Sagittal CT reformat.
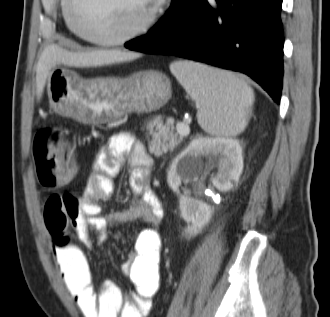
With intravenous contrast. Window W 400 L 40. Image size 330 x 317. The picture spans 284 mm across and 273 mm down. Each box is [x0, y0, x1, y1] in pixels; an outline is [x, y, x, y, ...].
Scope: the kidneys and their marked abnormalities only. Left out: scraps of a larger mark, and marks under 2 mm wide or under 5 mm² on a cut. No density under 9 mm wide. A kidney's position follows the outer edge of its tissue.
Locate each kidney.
Left kidney tissue: outline [200, 136, 231, 137, 241, 141, 244, 147, 244, 164, 239, 181, 238, 182, 232, 179, 230, 182, 234, 186, 230, 192, 222, 193, 215, 188, 212, 183, 212, 178, 216, 174, 219, 162, 222, 159, 221, 157, 215, 155, 207, 155, 202, 157, 197, 153, 188, 153, 179, 160, 176, 169, 178, 174, 182, 178, 181, 185, 179, 187, 181, 191, 184, 194, 187, 194, 191, 197, 195, 197, 196, 200, 205, 202, 209, 204, 211, 207, 217, 209, 212, 221, 195, 238, 189, 239, 187, 236, 181, 235, 185, 226, 180, 216, 178, 198, 172, 191, 170, 184, 166, 178, 165, 168, 170, 163, 170, 161, 185, 148, 189, 141].
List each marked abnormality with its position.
- Abnormality of the left kidney, anterior part, 26 x 22 mm, at [175, 152, 205, 180]; attenuation near 5 HU, hypodense to the adjacent parenchyma (95 HU).
- Left renal abnormality, at [181, 234, 190, 239]; seen only at its margin on this cut.
- Abnormality of the left kidney, posterior middle third, 6 x 4 mm, at [229, 178, 238, 186].